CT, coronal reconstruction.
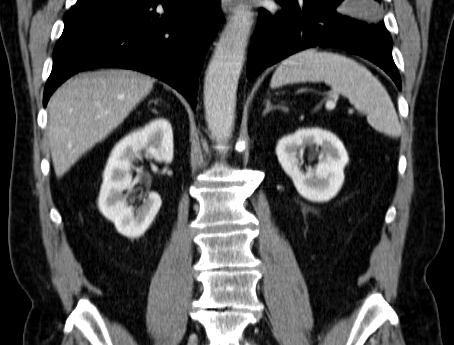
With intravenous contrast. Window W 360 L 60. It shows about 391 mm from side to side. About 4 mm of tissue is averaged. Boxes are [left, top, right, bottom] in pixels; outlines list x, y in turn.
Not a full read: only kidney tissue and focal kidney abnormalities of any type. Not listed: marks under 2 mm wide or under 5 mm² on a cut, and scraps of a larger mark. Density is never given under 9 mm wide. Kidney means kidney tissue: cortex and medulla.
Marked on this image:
Right kidney tissue: [96, 117, 175, 241]. Left kidney [274, 125, 350, 204].
No lesion is recorded in either kidney on this cut.